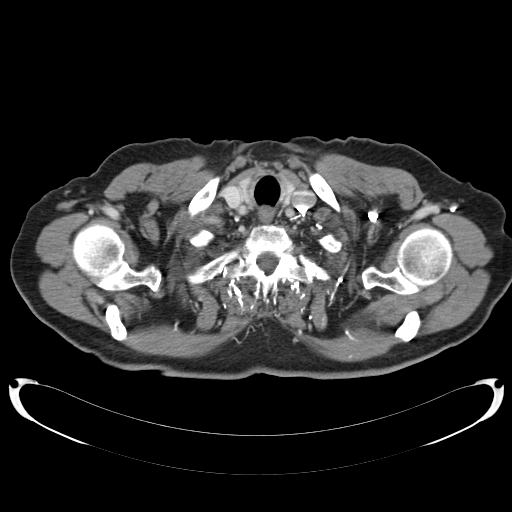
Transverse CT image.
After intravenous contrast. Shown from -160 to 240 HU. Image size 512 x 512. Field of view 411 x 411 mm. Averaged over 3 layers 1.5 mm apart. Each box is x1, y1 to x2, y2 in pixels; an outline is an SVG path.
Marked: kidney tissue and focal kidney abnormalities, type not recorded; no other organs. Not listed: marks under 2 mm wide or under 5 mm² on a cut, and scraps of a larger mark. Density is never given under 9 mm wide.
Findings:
The slice lies above the level of the kidneys, by about 27 cm; no kidney tissue is cut.